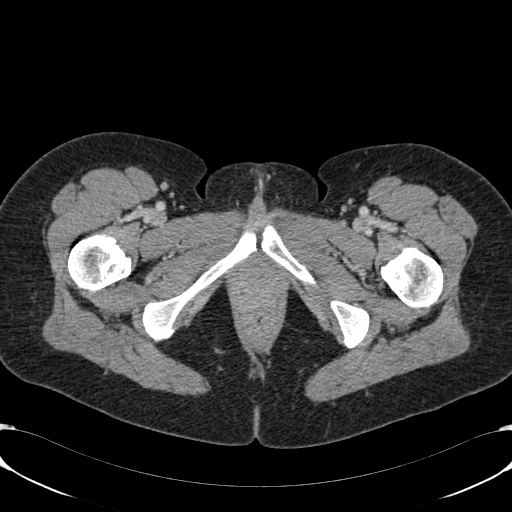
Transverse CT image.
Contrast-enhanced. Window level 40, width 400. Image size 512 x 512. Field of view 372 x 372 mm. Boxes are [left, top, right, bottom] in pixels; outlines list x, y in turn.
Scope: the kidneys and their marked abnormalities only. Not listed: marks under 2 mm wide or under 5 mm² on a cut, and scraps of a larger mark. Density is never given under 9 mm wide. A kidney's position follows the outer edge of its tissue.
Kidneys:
No kidney is on this slice, which lies roughly 20 cm below the level of the kidneys.